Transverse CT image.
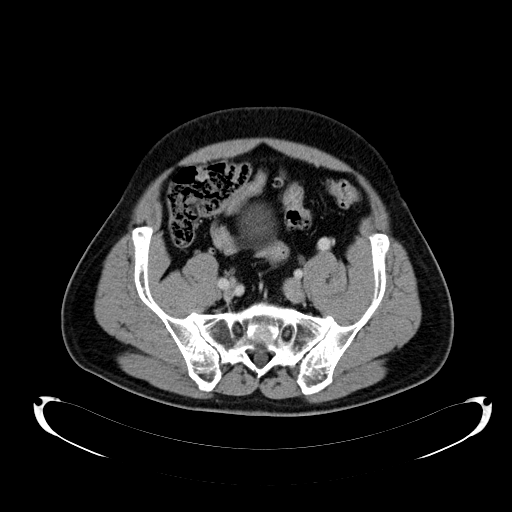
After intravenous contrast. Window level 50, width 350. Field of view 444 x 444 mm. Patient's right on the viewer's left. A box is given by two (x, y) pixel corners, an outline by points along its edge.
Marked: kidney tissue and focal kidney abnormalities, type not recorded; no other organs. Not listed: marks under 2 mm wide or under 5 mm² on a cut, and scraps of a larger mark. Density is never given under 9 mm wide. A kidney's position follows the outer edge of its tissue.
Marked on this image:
This slice is roughly 8 cm below the level of the kidneys and shows no kidney.